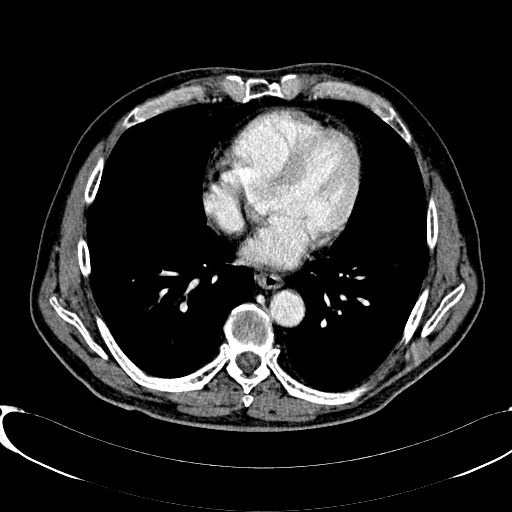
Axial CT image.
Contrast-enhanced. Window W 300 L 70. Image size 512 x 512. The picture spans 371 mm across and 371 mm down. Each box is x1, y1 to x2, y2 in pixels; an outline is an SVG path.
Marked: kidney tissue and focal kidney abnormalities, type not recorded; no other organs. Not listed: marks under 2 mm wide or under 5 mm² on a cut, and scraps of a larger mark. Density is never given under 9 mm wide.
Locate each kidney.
This slice is about 10 cm above the level of the kidneys and shows no kidney.
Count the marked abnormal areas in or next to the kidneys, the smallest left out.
None.